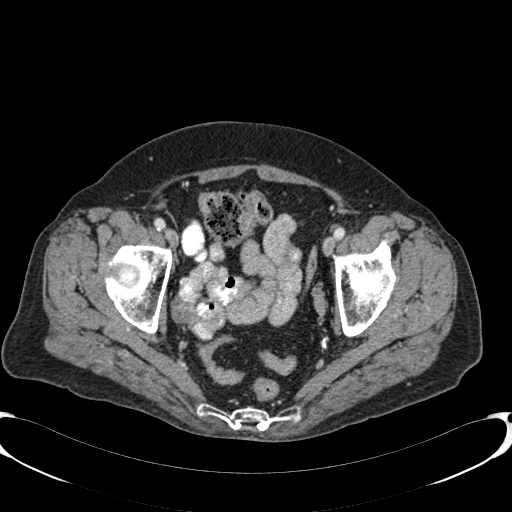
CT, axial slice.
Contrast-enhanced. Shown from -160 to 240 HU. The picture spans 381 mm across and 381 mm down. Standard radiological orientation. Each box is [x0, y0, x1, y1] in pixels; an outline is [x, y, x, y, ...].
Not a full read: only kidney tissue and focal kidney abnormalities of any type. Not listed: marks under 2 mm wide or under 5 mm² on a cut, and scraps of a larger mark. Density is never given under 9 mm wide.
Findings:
This slice is roughly 11 cm below the level of the kidney and shows no kidney.